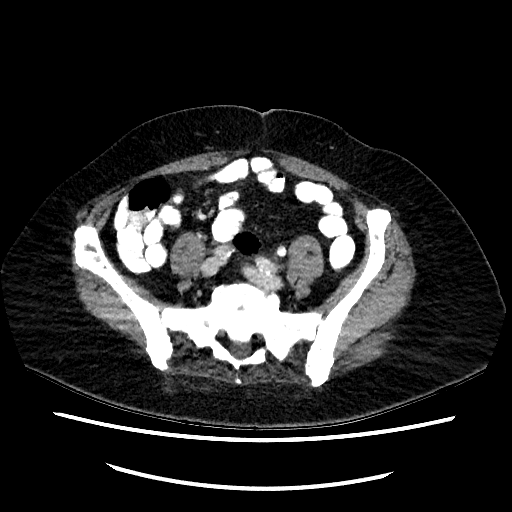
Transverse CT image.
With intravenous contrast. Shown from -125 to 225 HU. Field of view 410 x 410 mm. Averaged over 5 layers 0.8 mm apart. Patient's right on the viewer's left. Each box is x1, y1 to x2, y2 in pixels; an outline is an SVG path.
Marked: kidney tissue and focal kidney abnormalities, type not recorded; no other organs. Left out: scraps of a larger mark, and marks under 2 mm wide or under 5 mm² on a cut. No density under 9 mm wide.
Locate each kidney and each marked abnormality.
The slice lies below the level of the kidneys, by about 3 cm; no kidney tissue is cut.